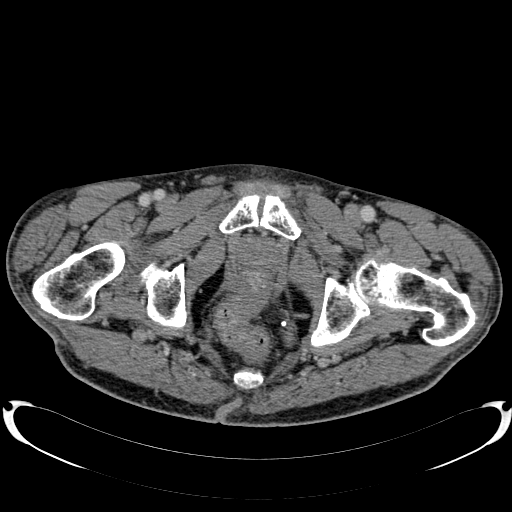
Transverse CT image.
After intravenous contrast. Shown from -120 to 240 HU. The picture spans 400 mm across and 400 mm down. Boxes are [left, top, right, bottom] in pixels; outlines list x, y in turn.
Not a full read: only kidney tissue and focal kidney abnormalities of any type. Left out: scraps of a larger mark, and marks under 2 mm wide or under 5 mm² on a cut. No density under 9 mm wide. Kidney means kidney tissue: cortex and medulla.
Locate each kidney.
This slice is roughly 17 cm below the level of the kidneys and shows no kidney.
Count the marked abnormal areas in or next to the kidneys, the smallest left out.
None.